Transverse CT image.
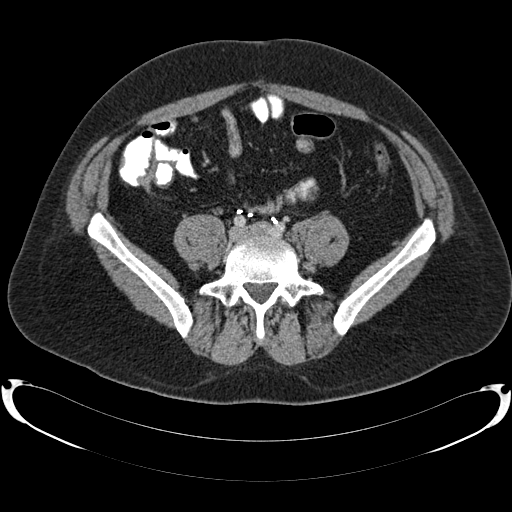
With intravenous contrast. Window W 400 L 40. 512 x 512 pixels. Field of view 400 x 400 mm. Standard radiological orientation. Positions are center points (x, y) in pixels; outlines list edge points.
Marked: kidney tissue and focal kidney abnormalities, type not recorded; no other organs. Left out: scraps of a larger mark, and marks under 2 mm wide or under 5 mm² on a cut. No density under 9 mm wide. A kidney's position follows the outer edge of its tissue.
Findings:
The slice lies below the level of the kidneys, by roughly 6 cm; no kidney tissue is cut.